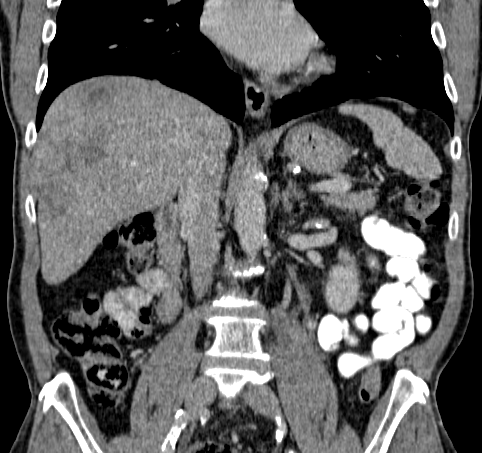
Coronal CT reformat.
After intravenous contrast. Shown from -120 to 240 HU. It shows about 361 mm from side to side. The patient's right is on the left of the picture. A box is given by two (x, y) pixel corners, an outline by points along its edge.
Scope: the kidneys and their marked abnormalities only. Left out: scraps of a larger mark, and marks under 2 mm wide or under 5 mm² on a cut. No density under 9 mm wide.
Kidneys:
The right kidney is not seen on this cut. Left kidney tissue: outline (340, 251) (348, 253) (350, 255) (355, 265) (356, 274) (358, 277) (358, 291) (356, 301) (346, 313) (339, 313) (329, 308) (326, 293) (326, 285) (330, 276) (331, 267) (333, 265) (338, 265) (340, 263) (338, 262) (337, 257) (337, 253).
No focal abnormality is recorded in the left kidney on this cut.